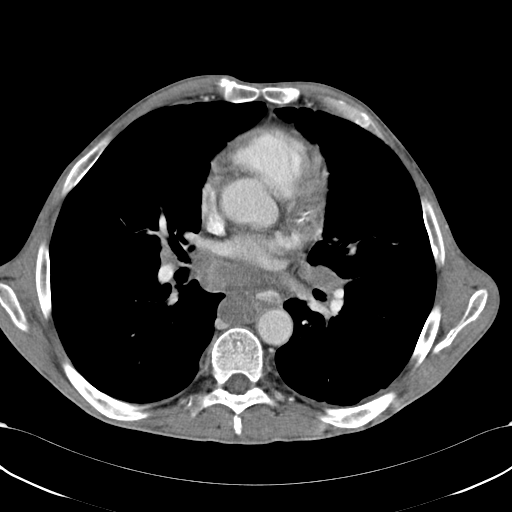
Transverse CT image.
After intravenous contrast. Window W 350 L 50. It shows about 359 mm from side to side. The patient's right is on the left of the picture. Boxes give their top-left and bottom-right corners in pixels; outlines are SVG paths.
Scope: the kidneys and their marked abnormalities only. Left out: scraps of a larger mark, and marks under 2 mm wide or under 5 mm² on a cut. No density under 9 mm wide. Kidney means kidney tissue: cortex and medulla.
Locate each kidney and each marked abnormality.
No kidney is on this slice, which lies roughly 16 cm above the level of the kidney.